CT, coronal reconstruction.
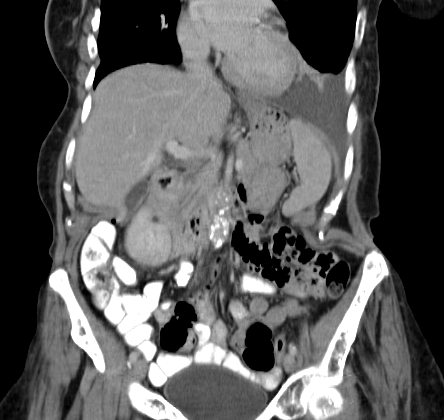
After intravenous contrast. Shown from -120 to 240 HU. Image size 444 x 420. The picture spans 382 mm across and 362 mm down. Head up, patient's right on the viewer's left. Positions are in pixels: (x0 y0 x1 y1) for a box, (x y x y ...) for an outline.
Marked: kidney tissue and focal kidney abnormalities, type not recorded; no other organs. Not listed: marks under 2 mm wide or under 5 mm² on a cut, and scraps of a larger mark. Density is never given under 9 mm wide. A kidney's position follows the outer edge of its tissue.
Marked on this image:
Right kidney tissue: outline (140 209 146 209 146 211 150 214 151 218 155 222 167 227 171 237 170 256 163 263 157 265 141 265 129 256 126 251 125 234 127 228). No left kidney on this image.
No focal abnormality is marked in the right kidney on this image.